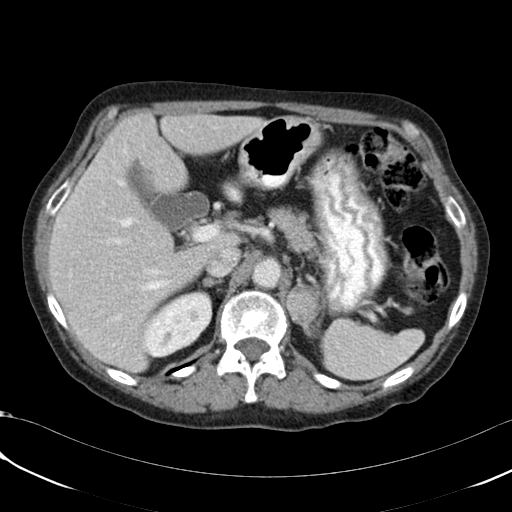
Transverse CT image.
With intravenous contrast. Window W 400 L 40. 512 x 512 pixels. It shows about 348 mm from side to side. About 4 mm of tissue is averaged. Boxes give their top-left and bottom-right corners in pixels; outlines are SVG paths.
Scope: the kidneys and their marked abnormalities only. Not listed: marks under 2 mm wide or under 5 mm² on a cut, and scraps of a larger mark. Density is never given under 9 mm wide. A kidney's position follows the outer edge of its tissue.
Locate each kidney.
The right renal parenchyma is at x1=142 y1=290 x2=214 y2=359, at the level of its upper pole. No left kidney on this image.
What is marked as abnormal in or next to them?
No focal lesion is recorded in the right kidney on this cut.